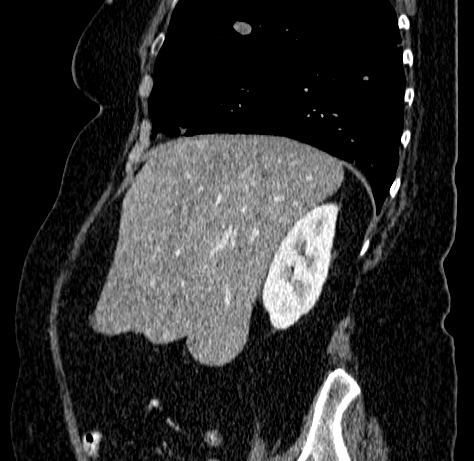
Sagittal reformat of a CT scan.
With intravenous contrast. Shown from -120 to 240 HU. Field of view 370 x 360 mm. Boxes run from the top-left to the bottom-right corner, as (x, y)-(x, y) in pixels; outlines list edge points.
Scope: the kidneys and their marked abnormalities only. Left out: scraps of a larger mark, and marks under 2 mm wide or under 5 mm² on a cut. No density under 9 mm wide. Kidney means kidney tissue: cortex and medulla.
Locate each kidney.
Right kidney tissue: outline (322, 205) (335, 205) (338, 207) (339, 210) (337, 222) (335, 224) (334, 229) (334, 240) (332, 249) (330, 251) (329, 271) (326, 274) (323, 288) (321, 289) (319, 295) (319, 299) (316, 301) (314, 307) (310, 311) (302, 315) (291, 326) (283, 330) (279, 330) (275, 328) (271, 322) (269, 313) (266, 310) (264, 303) (264, 288) (266, 281) (268, 279) (271, 265) (274, 262) (275, 255) (278, 252) (281, 244) (294, 225) (302, 217) (310, 213) (313, 209).
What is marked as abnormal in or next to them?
The right kidney shows no marked focal lesion here.